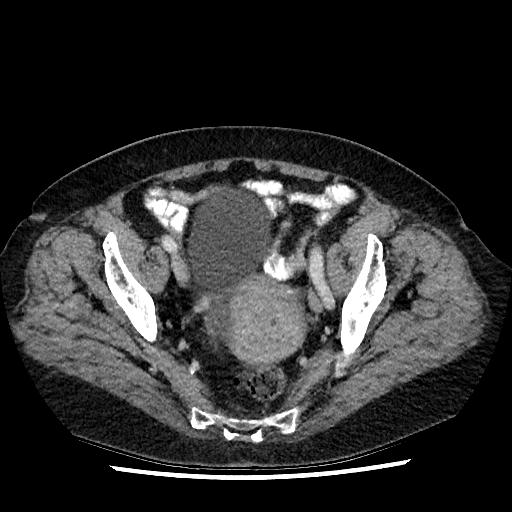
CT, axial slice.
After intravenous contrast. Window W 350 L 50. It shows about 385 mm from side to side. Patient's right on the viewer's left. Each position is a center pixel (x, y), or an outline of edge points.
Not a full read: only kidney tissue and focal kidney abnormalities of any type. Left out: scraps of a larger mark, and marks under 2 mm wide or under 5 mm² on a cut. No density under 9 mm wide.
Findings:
No kidney is on this slice, which lies about 13 cm below the level of the kidneys.